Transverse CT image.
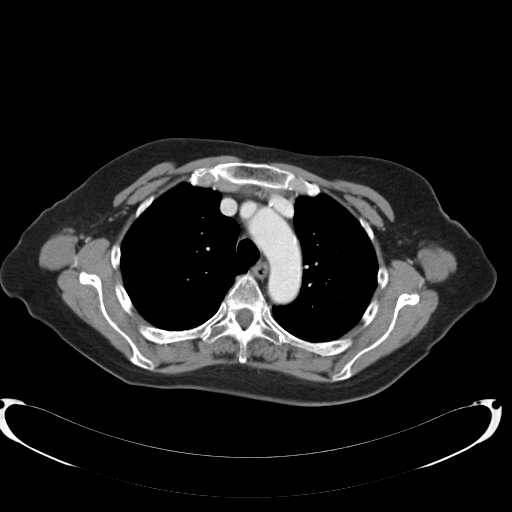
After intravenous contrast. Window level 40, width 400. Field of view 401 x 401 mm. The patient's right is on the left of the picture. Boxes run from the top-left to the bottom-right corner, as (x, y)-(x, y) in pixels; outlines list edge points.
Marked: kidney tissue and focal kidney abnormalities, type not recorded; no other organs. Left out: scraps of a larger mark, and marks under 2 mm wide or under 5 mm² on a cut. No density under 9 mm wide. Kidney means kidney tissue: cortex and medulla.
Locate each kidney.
No kidney is on this slice, which lies about 18 cm above the level of the kidneys.
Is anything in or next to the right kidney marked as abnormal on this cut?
No.
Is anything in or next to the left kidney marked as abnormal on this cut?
No.